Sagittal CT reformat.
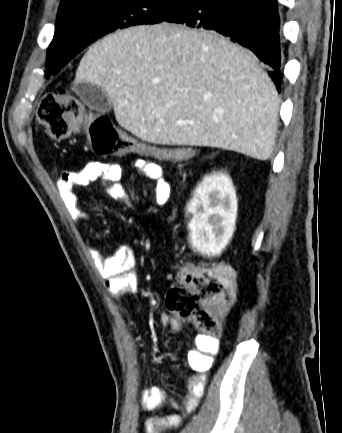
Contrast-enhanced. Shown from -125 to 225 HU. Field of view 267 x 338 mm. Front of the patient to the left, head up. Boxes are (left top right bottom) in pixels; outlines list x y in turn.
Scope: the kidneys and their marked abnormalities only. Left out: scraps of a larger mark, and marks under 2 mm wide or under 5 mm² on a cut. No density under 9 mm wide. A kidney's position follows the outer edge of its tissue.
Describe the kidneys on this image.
Right kidney tissue: outline (214 173 227 173 233 178 234 187 238 193 239 208 237 210 238 216 234 234 230 236 228 244 221 252 216 256 210 257 204 255 193 248 189 240 189 236 187 234 188 222 186 220 185 212 187 208 187 202 193 193 198 181).
No focal abnormality is marked in the right kidney on this image.